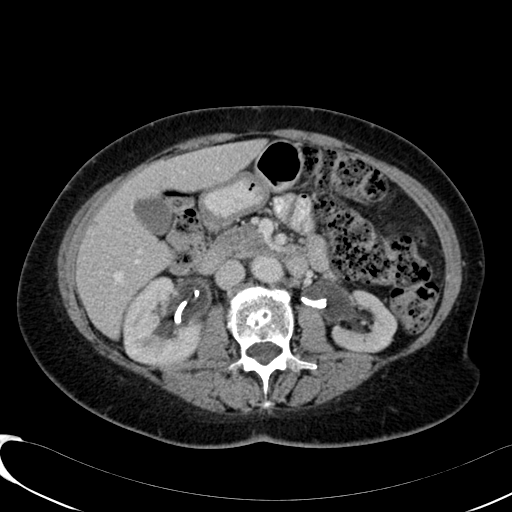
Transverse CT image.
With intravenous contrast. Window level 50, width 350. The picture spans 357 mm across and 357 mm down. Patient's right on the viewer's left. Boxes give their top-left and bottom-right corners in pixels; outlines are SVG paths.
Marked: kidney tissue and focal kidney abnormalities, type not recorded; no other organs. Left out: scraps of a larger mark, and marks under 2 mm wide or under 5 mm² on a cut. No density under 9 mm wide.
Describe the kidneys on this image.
Right kidney tissue: outline M162 277H166L172 281V283L174 284V293L164 304L160 303L158 305V308L156 309L155 312L158 314L159 324L156 328L155 333L162 337L171 338L176 335L179 328L186 327L191 323L201 324L202 327L201 334L199 335L198 344L196 345L195 350L192 352V354L189 355V357H187L185 360L177 361L176 363L170 364L169 366H153L152 364L142 363L141 361L135 360L129 356L128 352L123 347V323L125 320L126 313L128 312L129 305L135 299L136 295L140 293L143 288L151 281L157 280L158 278Z, cut through its mid portion. Left kidney tissue: outline M359 290L367 291L368 293L373 294L375 297L379 298L384 306L390 311L392 316H394L397 322V330L393 335L392 341L390 342L389 346L385 347L383 350L378 351L377 353H367L366 351L346 349L345 347H341L339 344H337L333 338V328L338 324L339 326L346 328L347 330L354 331L355 333L366 334L370 332L371 326L374 322L373 315L369 311L360 308L350 298L351 293Z; the slice crosses its mid portion.
No abnormality is recorded in either kidney on this cut.